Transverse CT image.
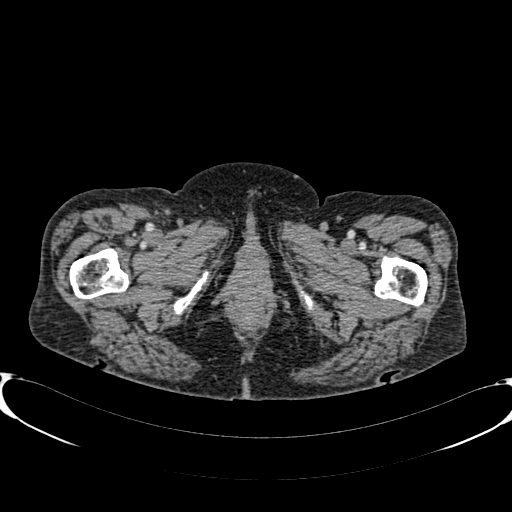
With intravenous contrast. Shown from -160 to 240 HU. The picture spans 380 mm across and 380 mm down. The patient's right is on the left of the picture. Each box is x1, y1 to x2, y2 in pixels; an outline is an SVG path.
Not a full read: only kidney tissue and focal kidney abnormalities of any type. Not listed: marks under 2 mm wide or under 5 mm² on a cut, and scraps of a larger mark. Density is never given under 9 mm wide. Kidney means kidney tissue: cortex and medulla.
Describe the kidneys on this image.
The slice lies below the level of the kidney, by about 19 cm; no kidney tissue is cut.